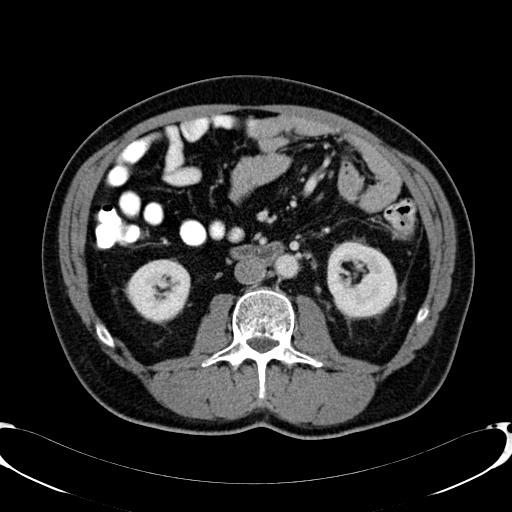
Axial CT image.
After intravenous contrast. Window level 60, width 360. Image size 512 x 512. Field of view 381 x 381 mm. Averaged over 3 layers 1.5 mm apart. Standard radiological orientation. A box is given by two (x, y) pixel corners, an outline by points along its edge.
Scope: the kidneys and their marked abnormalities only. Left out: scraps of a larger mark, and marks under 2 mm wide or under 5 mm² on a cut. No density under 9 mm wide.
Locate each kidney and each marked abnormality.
Right kidney tissue: (127, 257)-(193, 325), at the level of its lower pole. The left renal parenchyma is at (325, 240)-(399, 320), at the level of its lower pole.
Abnormality of the left kidney, at (354, 238)-(366, 245); seen only at its margin on this cut.
No focal abnormality is marked in the right kidney on this image.